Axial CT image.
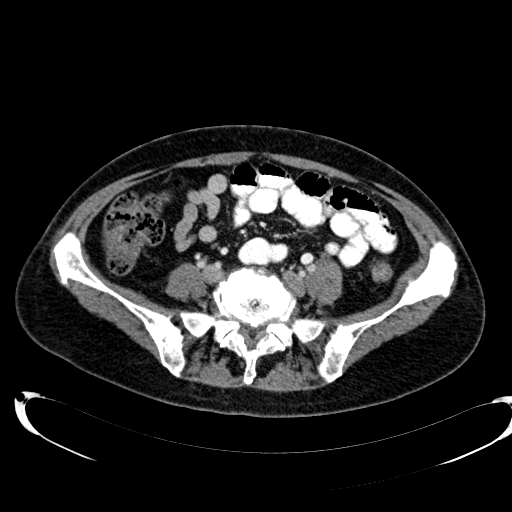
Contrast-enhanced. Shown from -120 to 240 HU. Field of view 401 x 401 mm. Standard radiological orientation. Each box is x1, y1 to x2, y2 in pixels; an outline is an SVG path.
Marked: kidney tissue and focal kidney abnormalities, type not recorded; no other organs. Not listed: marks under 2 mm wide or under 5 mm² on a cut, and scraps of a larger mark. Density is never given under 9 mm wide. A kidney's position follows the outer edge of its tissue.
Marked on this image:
No kidney is on this slice, which lies less than 3 cm below the level of the kidneys.